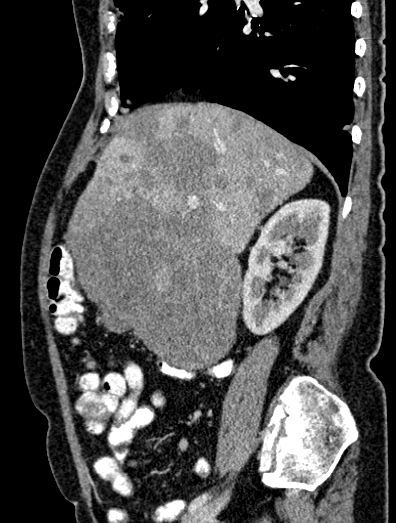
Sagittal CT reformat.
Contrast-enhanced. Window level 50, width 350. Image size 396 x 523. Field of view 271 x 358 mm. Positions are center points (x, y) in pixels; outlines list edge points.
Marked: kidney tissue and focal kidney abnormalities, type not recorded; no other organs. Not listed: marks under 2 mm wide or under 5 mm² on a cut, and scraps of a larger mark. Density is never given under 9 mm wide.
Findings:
Right kidney tissue: outline (303, 199) (321, 199) (327, 202) (330, 207) (330, 223) (321, 267) (318, 275) (314, 278) (305, 298) (293, 313) (276, 328) (269, 332) (265, 334) (255, 334) (247, 328) (243, 316) (243, 285) (245, 281) (246, 270) (249, 264) (251, 252) (258, 239) (259, 233) (264, 225) (285, 205).
No focal abnormality is marked in the right kidney on this image.